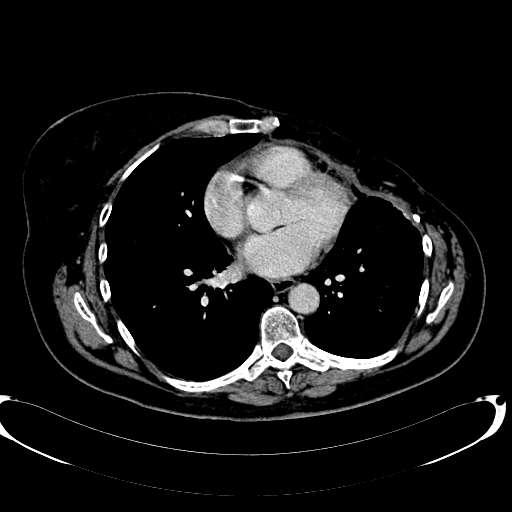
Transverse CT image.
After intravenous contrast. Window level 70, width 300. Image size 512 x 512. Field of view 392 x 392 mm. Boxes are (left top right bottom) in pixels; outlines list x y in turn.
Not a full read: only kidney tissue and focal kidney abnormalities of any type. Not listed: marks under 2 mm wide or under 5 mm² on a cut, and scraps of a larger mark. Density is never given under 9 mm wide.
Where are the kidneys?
No kidney is on this slice, which lies roughly 11 cm above the level of the kidneys.
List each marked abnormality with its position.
None.